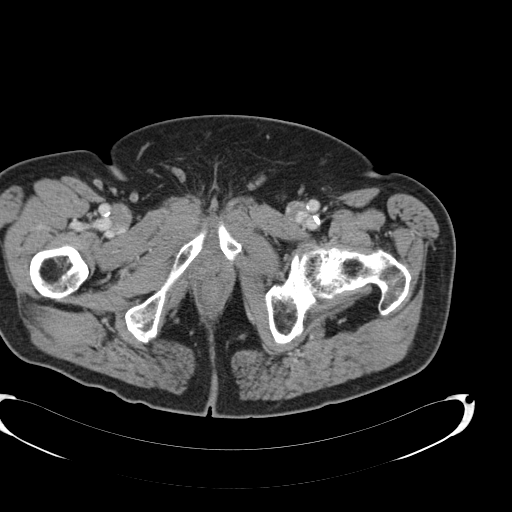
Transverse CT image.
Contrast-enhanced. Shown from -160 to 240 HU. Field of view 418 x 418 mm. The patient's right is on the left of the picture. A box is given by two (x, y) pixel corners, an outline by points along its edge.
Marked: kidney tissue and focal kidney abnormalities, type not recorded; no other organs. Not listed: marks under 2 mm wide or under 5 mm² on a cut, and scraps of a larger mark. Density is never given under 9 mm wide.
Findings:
The slice lies below the level of the kidneys, by about 18 cm; no kidney tissue is cut.